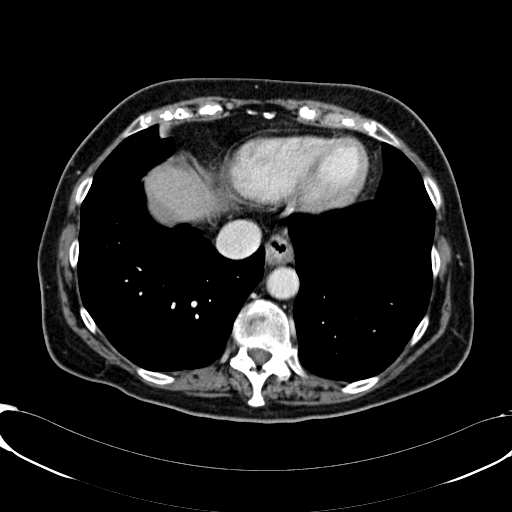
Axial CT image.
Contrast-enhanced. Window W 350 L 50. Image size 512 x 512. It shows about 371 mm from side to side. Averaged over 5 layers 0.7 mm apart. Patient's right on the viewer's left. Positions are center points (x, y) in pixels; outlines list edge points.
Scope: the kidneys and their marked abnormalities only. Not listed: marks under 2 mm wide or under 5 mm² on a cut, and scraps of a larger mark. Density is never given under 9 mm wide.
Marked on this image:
No kidney is on this slice, which lies about 3 cm above the level of the kidneys.